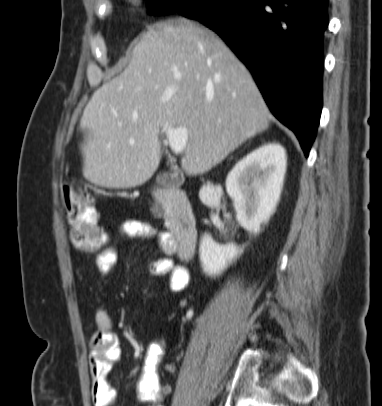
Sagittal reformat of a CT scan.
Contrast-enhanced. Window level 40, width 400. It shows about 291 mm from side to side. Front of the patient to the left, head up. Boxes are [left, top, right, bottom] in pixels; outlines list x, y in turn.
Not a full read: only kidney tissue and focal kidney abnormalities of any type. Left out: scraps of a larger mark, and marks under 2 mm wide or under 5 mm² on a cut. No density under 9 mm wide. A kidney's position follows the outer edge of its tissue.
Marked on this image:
Right kidney tissue: in two parts, outline [205, 233, 209, 233, 215, 240, 221, 244, 234, 243, 237, 245, 239, 249, 237, 257, 219, 275, 208, 275, 202, 267, 200, 259, 200, 241] and outline [270, 142, 280, 144, 286, 154, 284, 183, 281, 190, 280, 200, 271, 218, 260, 226, 259, 232, 252, 233, 248, 232, 238, 223, 233, 201, 227, 193, 226, 179, 240, 160, 251, 152, 262, 147, 264, 144].
| Finding | Site and notes | Size | Density | Location |
|---|---|---|---|---|
| focal abnormality, right kidney | under 5 mm on this cut | - | - | [259, 222, 267, 230] |